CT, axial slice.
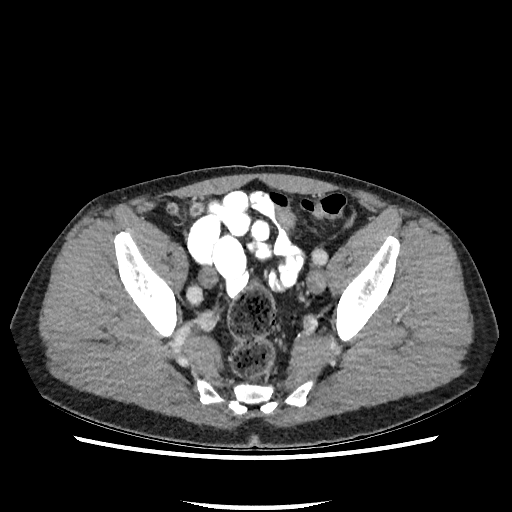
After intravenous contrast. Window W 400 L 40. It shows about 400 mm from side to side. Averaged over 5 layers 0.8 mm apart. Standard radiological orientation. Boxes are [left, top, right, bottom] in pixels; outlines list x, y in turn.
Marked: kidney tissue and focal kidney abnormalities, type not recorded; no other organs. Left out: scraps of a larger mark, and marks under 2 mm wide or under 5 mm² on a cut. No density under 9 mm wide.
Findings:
This slice is roughly 14 cm below the level of the kidneys and shows no kidney.